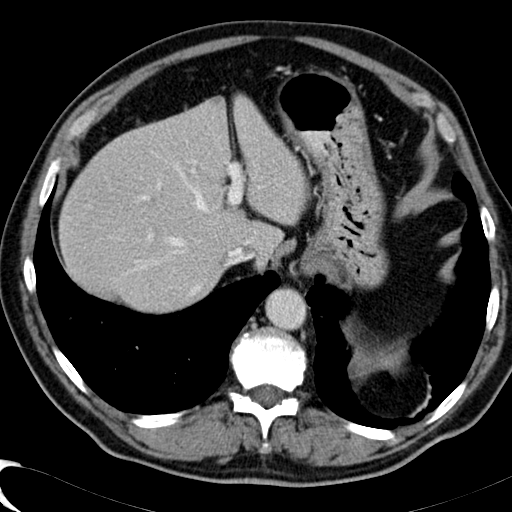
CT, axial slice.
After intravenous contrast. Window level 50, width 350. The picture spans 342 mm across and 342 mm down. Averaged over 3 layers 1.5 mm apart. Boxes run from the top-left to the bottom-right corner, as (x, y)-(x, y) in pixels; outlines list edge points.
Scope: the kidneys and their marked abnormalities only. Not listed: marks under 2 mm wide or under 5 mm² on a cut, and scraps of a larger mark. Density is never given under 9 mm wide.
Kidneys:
No kidney is on this slice, which lies roughly 4 cm above the level of the kidneys.